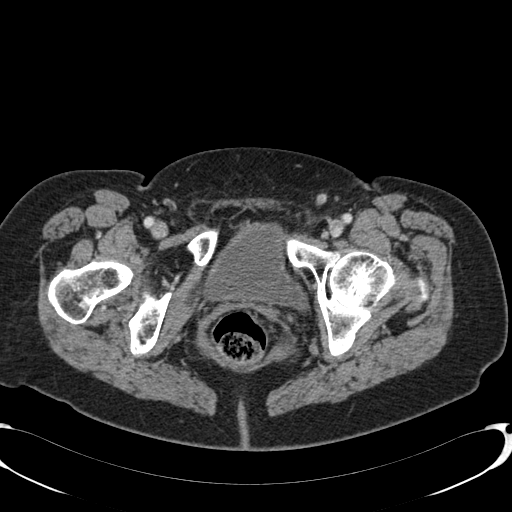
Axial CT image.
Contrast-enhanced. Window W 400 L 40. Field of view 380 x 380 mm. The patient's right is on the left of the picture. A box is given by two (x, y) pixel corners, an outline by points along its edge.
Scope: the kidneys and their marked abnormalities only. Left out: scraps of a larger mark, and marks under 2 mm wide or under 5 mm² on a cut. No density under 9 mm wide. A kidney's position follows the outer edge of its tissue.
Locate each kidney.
No kidney is on this slice, which lies roughly 17 cm below the level of the kidneys.
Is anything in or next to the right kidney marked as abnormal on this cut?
No.
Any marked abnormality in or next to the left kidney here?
No.